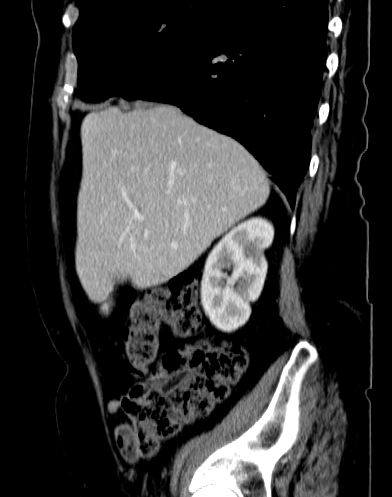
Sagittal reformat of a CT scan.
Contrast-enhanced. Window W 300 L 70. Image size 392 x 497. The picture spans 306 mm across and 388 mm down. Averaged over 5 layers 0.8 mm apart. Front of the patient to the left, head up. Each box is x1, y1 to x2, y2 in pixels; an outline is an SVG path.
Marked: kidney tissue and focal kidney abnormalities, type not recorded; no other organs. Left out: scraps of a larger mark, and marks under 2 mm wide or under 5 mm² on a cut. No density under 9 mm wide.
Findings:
Right kidney tissue: outline M254 217H260L268 220L272 224L274 229L273 242L264 253V256L268 265L264 280V285L261 290L259 299L249 303L251 304V315L245 324L236 330L231 332H224L214 326L205 313L202 304L201 282L203 278L205 263L214 246L224 235L239 223Z.